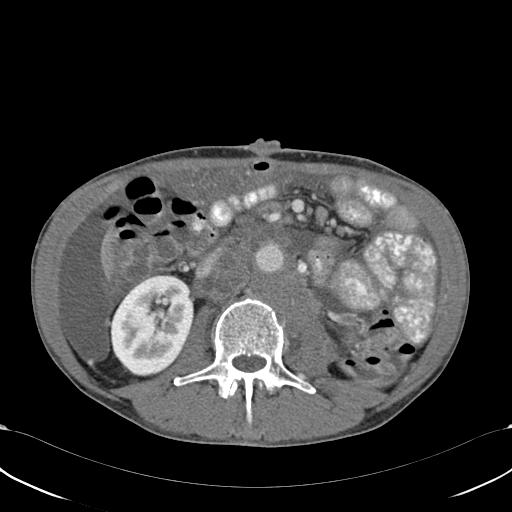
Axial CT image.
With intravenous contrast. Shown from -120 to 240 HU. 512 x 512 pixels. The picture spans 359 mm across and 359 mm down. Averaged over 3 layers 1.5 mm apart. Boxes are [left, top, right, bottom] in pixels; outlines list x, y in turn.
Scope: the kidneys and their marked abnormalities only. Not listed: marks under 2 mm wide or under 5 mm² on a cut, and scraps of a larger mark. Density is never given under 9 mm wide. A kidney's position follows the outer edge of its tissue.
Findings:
The right renal parenchyma is at [109, 274, 195, 377]. The left renal fossa holds no kidney.
No focal abnormality is recorded in the right kidney on this cut.